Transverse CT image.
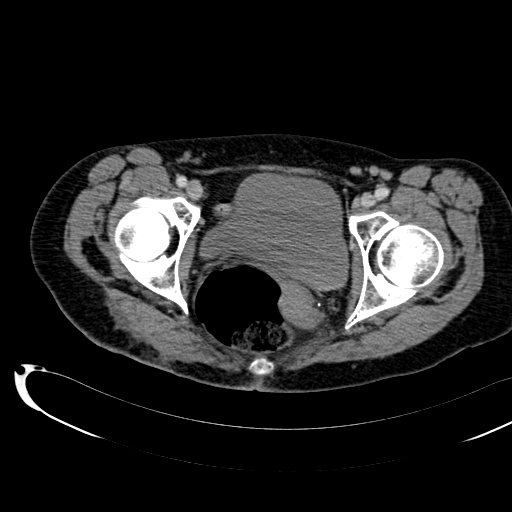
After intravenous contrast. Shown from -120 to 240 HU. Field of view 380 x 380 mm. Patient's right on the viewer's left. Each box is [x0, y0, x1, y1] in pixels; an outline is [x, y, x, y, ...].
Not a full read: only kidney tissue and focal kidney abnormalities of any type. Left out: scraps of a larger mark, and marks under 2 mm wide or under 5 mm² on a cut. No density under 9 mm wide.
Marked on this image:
The slice lies below the level of the kidneys, by about 19 cm; no kidney tissue is cut.